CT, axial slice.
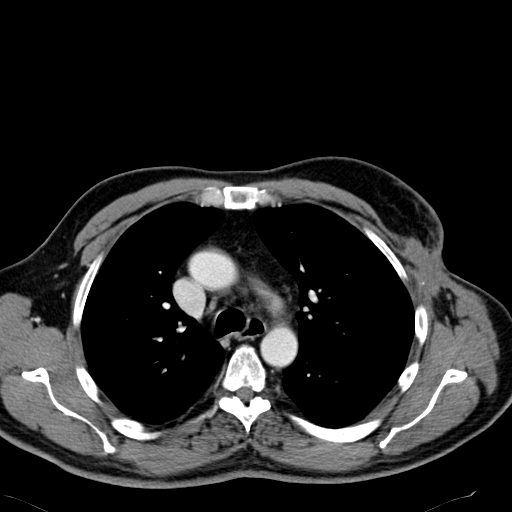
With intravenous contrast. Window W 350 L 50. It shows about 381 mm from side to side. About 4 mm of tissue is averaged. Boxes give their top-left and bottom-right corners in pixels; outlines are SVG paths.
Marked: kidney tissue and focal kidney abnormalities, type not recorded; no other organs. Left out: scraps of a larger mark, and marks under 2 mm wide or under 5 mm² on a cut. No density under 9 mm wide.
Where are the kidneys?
This slice is about 18 cm above the level of the kidneys and shows no kidney.
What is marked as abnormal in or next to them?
None.